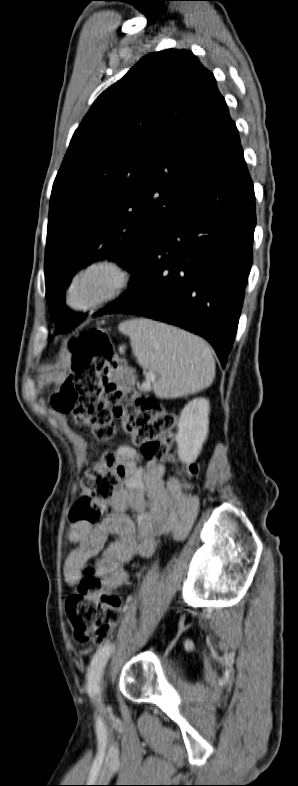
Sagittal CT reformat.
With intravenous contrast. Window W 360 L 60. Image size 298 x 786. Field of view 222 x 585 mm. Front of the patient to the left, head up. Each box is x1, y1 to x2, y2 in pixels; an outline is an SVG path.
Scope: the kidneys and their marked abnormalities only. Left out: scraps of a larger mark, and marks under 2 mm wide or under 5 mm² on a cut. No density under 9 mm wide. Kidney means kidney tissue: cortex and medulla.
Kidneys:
Left kidney x1=173 y1=395 x2=212 y2=464.
No abnormality is recorded in the left kidney on this cut.